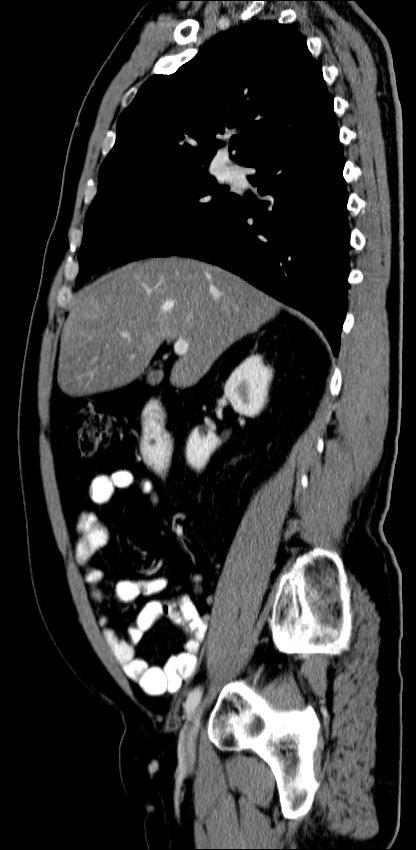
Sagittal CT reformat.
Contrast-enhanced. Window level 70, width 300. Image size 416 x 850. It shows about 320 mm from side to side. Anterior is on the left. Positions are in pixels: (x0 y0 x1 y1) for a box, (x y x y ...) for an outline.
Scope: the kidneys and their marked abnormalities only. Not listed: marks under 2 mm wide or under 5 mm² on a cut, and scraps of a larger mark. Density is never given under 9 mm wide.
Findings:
Right kidney tissue: in two parts, outline (194 429 197 429 198 434 201 438 204 438 207 435 209 430 215 431 218 435 218 439 220 442 220 446 213 454 209 461 200 470 194 469 190 465 185 454 189 435) and outline (252 355 262 356 264 363 272 369 272 378 270 381 271 384 269 385 266 392 265 408 258 415 254 417 248 417 236 413 233 409 232 403 225 395 224 386 228 377 239 364 244 359).
- 11 x 9 mm abnormality of the right kidney, at (196 424 210 439); attenuation near 30 HU, lower than the kidney tissue beside it (about 165 HU).